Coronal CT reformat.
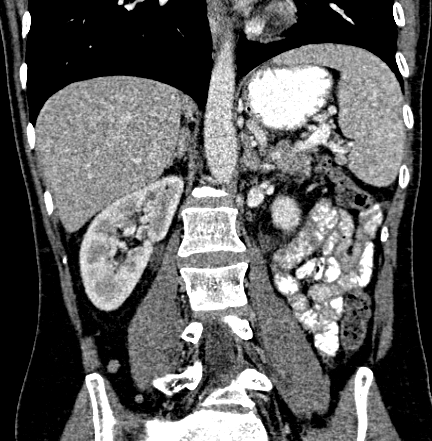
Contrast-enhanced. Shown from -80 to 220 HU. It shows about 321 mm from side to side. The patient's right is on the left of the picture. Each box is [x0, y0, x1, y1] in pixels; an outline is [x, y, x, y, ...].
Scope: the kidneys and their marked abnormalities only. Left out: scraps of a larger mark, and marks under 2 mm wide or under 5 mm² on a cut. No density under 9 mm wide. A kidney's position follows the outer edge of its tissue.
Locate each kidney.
Right kidney [77, 174, 185, 313]. Left kidney tissue: [270, 194, 302, 233].
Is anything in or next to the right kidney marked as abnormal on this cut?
No. The right kidney shows no marked abnormality here.
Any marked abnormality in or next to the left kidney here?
No. No abnormality is recorded in the left kidney on this cut.